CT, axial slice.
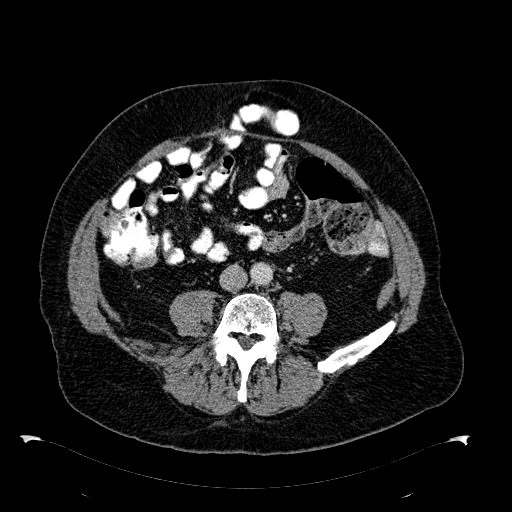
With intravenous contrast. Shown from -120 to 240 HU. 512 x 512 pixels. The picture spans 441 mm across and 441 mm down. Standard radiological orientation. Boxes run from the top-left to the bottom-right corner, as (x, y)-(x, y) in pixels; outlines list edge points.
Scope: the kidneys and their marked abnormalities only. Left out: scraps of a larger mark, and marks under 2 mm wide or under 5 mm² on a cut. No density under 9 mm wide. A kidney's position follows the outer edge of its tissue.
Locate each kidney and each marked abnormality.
The slice lies below the level of the kidneys, by about 4 cm; no kidney tissue is cut.